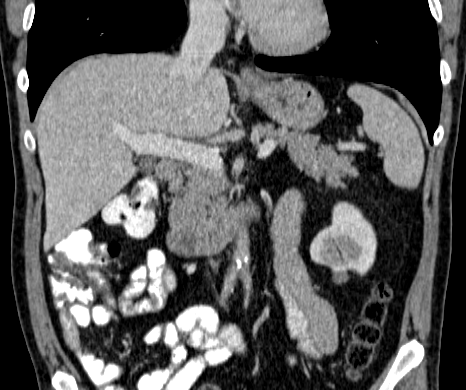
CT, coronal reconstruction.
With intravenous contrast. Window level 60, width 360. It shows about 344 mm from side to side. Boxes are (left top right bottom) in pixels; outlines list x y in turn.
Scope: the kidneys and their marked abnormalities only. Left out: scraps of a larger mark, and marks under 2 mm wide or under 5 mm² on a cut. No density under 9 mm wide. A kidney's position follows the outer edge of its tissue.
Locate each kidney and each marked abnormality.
No right kidney on this image. Left kidney tissue: outline (340 203 346 203 359 211 369 223 375 234 376 253 374 256 372 266 365 274 358 274 356 272 351 272 349 270 344 275 333 275 333 271 328 266 316 264 312 259 311 244 313 240 323 228 329 225 329 222 334 218 334 209).
The left kidney has a focal lesion of 1.2 x 0.8 cm, lower pole, at (331 273 349 285).